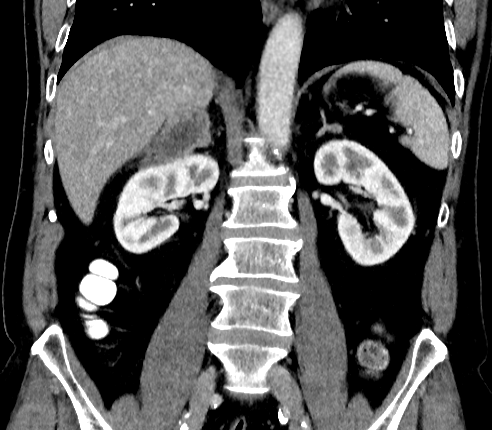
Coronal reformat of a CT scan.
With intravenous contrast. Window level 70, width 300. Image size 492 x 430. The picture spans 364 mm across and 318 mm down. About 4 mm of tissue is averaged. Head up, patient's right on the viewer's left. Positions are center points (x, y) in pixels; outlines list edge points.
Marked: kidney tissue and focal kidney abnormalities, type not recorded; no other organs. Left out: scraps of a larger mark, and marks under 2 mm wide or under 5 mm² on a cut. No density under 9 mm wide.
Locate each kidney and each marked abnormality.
Right kidney tissue: outline (192, 154) (207, 156) (216, 163) (218, 168) (218, 180) (215, 186) (210, 192) (205, 194) (188, 193) (186, 195) (153, 205) (147, 213) (147, 216) (158, 218) (165, 215) (174, 215) (177, 217) (179, 222) (177, 231) (165, 243) (147, 253) (134, 254) (126, 250) (116, 237) (114, 228) (114, 217) (122, 191) (131, 177) (139, 170) (149, 166) (176, 160). Left kidney tissue: outline (345, 139) (358, 142) (375, 153) (384, 162) (404, 190) (414, 215) (413, 230) (407, 241) (396, 254) (379, 265) (363, 266) (358, 264) (351, 257) (340, 239) (337, 222) (339, 212) (341, 210) (346, 210) (357, 219) (363, 232) (371, 235) (373, 234) (377, 230) (376, 224) (374, 221) (374, 212) (379, 207) (376, 200) (359, 182) (354, 185) (343, 182) (341, 182) (336, 185) (323, 185) (316, 178) (314, 170) (314, 159) (318, 149) (329, 141).
| Finding and side | Description | Size on this cut | Attenuation | Position |
|---|---|---|---|---|
| mass next to the right kidney | probably adrenal | 60 x 32 mm | about 45 HU inside, darker than the nearby kidney tissue (about 175 HU) | outline (199, 111) (206, 113) (211, 122) (207, 131) (210, 136) (210, 142) (208, 145) (204, 147) (198, 147) (187, 156) (178, 159) (146, 167) (143, 166) (146, 159) (146, 156) (141, 151) (148, 143) (149, 139) (161, 130) (166, 122) (175, 115) |
The left kidney shows no marked lesion here.